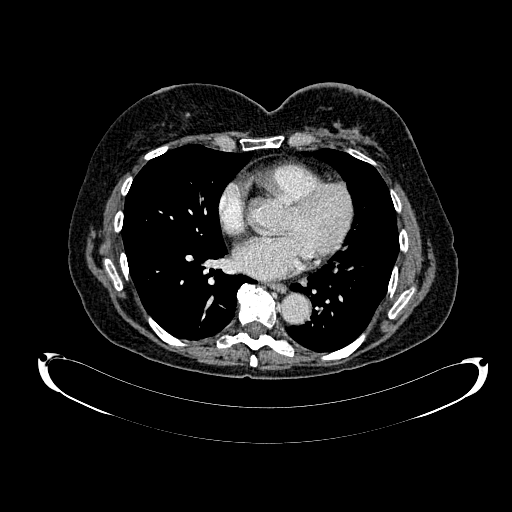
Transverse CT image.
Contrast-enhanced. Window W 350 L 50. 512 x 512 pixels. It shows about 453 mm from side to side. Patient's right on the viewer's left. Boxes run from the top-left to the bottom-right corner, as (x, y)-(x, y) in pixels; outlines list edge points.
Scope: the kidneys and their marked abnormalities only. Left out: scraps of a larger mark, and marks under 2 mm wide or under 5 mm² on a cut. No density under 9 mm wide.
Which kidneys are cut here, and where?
The slice lies above the level of the kidneys, by about 11 cm; no kidney tissue is cut.
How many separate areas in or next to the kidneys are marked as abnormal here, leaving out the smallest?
None.